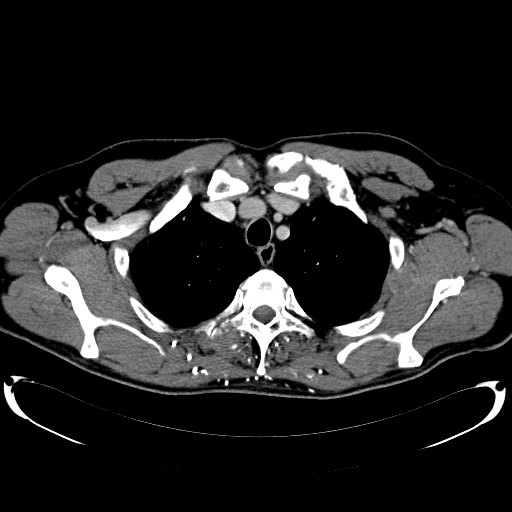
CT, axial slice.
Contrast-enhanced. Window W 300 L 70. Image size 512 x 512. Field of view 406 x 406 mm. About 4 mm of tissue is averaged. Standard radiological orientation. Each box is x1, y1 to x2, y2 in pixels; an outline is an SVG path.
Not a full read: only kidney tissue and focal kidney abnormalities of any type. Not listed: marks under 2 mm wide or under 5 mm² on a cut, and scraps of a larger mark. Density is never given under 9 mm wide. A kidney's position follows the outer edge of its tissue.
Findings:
This slice is about 26 cm above the level of the kidneys and shows no kidney.